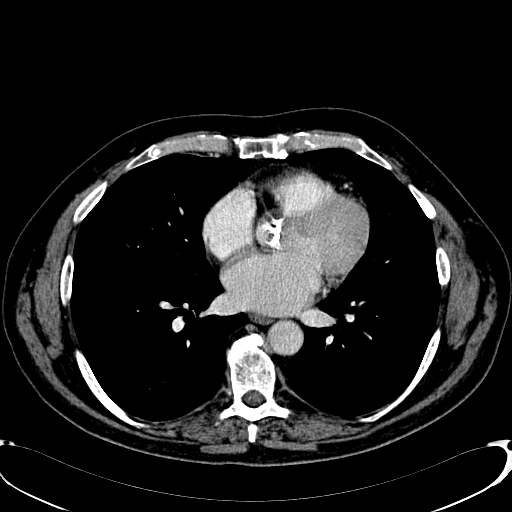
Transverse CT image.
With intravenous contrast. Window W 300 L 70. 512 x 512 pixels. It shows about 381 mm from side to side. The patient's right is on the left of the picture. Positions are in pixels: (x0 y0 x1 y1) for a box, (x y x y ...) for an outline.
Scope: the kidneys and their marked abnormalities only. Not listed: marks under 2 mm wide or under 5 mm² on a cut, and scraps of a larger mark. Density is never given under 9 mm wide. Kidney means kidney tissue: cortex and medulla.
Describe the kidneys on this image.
No kidney is on this slice, which lies about 13 cm above the level of the kidneys.